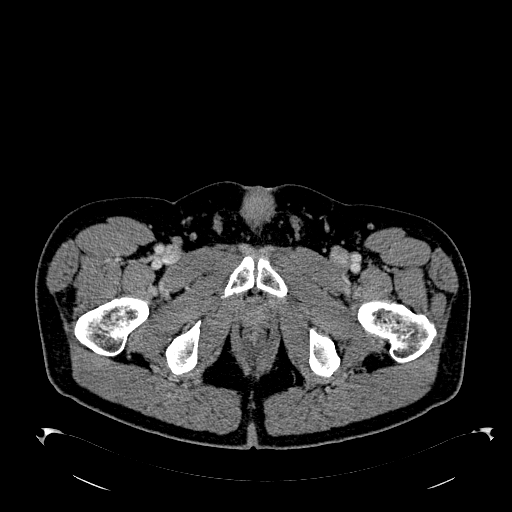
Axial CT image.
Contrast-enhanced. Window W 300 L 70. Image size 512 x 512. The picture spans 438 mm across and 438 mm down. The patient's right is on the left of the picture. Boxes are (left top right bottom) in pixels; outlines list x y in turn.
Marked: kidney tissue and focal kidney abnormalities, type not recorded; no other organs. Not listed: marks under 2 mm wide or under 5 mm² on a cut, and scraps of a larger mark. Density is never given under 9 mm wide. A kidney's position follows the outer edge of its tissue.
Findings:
No kidney is on this slice, which lies about 19 cm below the level of the kidneys.